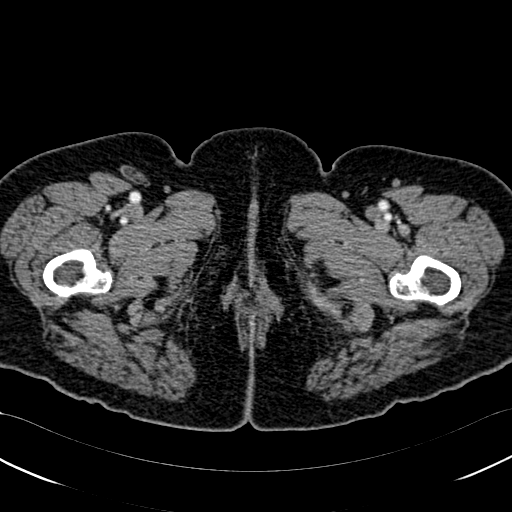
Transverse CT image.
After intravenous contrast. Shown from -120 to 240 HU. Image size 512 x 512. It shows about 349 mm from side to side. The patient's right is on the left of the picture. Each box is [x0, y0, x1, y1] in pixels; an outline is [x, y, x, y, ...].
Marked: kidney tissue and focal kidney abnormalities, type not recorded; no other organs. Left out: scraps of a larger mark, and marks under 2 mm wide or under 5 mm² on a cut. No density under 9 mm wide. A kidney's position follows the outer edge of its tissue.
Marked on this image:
This slice is about 22 cm below the level of the kidneys and shows no kidney.